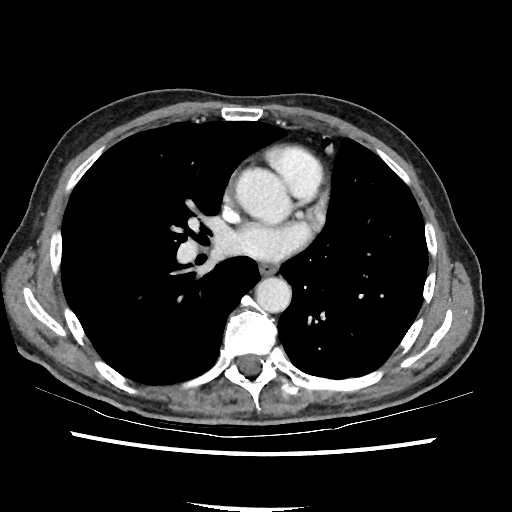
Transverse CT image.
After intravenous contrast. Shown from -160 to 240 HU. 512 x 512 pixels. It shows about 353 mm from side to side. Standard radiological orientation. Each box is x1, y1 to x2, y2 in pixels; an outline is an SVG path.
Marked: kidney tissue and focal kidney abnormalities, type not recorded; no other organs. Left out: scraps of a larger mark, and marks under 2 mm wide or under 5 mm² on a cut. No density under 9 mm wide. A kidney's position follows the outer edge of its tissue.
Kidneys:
This slice is about 10 cm above the level of the kidneys and shows no kidney.